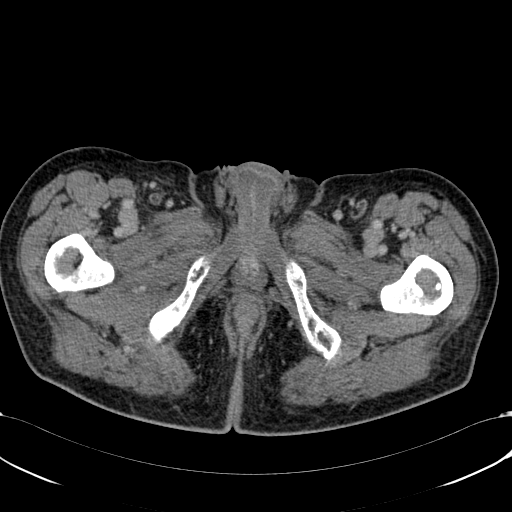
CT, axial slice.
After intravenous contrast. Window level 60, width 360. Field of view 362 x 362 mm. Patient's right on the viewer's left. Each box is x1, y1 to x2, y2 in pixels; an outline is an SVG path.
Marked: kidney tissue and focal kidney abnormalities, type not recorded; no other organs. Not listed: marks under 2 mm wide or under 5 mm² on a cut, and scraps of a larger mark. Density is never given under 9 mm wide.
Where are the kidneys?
This slice is about 23 cm below the level of the kidneys and shows no kidney.
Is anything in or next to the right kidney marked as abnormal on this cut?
No.
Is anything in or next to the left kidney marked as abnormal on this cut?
No.